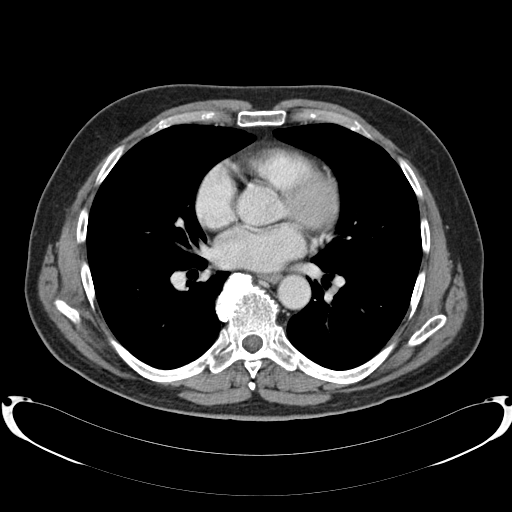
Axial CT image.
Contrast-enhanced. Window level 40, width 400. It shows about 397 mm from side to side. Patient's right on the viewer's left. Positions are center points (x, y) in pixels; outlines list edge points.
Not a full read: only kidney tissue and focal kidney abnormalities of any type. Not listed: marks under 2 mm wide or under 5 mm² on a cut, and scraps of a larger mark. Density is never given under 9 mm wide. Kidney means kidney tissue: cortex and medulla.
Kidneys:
No kidney is on this slice, which lies roughly 13 cm above the level of the kidneys.